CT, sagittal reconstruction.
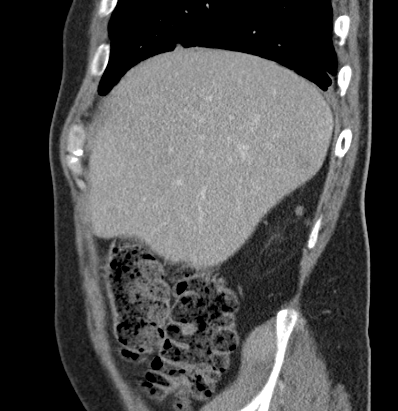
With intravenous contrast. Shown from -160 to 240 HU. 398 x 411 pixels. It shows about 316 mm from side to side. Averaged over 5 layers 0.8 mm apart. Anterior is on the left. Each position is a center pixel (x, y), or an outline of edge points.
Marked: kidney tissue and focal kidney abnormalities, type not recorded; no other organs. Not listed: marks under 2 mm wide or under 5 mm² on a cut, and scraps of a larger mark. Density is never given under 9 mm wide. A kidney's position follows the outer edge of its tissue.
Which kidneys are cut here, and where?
No right kidney tissue is outlined on this cut, only the lesion.
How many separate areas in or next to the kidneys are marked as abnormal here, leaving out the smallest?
One.
The right kidney has a lesion of 0.8 x 0.6 cm, mid portion, at center (299, 210).